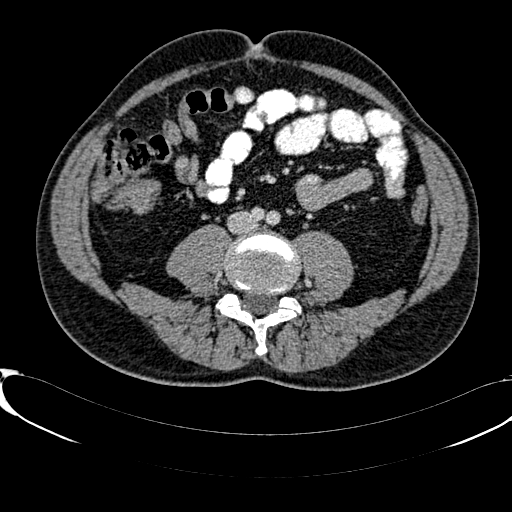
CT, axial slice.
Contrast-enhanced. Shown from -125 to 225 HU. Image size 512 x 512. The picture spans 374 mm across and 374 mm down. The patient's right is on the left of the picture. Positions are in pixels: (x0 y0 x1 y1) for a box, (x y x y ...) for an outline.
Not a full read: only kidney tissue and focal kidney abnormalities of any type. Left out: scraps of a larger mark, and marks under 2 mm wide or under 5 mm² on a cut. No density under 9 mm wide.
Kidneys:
This slice is roughly 3 cm below the level of the kidneys and shows no kidney.